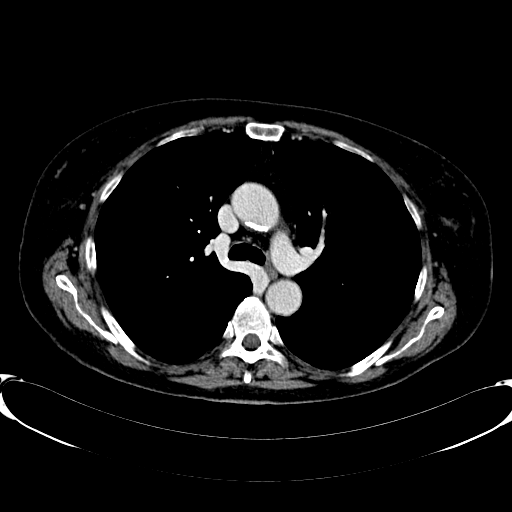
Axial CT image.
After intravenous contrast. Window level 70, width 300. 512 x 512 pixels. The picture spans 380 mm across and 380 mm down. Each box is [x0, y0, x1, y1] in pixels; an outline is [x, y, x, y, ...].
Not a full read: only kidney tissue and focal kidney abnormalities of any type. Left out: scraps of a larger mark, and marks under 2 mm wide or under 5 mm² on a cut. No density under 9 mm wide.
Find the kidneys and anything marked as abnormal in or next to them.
The slice lies above the level of the kidney, by roughly 20 cm; no kidney tissue is cut.